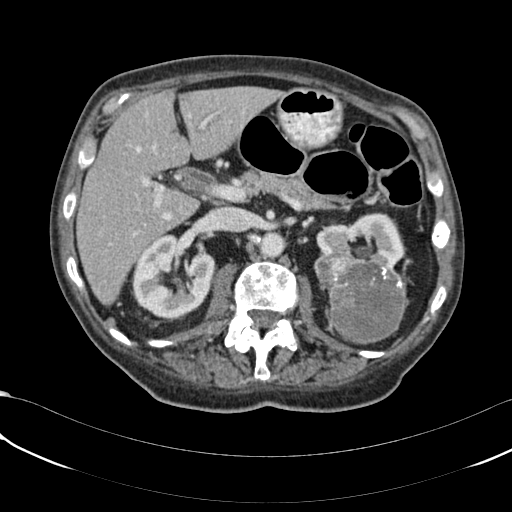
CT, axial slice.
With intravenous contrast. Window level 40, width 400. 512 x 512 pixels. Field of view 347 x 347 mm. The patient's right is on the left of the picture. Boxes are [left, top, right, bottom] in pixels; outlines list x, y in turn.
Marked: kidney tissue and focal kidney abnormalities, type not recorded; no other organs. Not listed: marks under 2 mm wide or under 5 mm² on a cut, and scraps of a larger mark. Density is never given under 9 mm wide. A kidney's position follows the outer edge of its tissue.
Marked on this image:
The right renal parenchyma is at [131, 233, 216, 320]. Left kidney tissue: outline [366, 215, 386, 216, 394, 223, 399, 231, 399, 234, 402, 239, 403, 251, 401, 257, 392, 270, 384, 266, 381, 266, 376, 262, 357, 258, 368, 257, 374, 252, 375, 243, 372, 239, 362, 238, 354, 240, 350, 245, 350, 249, 354, 257, 339, 252, 324, 254, 320, 246, 318, 246, 318, 234, 320, 236, 323, 231, 330, 228, 330, 226, 345, 225, 348, 228, 349, 228, 352, 227, 359, 218].
Lesion of the left kidney, 72 by 57 mm, outline [332, 252, 348, 254, 359, 260, 377, 262, 382, 266, 385, 266, 397, 272, 400, 275, 405, 285, 407, 302, 405, 304, 405, 310, 401, 323, 395, 333, 372, 343, 356, 344, 342, 336, 332, 327, 329, 320, 330, 291, 320, 284, 318, 276, 314, 270, 314, 263, 319, 257]; mean about 45 HU, lower than the kidney tissue beside it (about 95 HU), with spots above 300 HU.
The right kidney shows no marked lesion here.